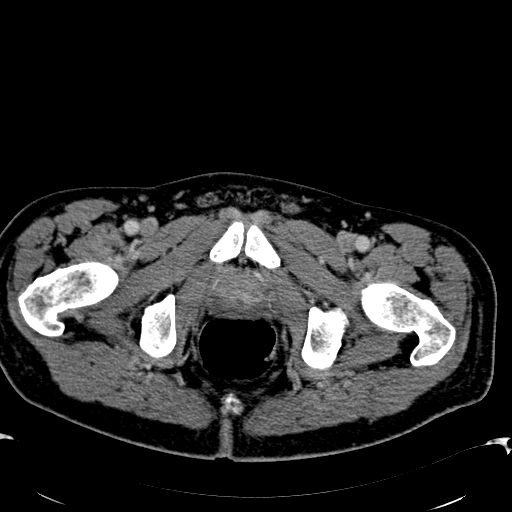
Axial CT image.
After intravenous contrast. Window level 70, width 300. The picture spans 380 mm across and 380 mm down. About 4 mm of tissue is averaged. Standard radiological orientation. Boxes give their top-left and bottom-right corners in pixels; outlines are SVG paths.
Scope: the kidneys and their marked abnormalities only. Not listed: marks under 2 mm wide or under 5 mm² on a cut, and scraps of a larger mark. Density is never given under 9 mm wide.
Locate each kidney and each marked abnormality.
This slice is roughly 13 cm below the level of the kidneys and shows no kidney.